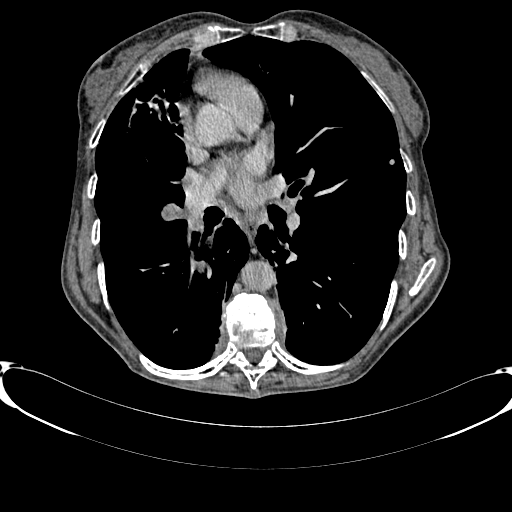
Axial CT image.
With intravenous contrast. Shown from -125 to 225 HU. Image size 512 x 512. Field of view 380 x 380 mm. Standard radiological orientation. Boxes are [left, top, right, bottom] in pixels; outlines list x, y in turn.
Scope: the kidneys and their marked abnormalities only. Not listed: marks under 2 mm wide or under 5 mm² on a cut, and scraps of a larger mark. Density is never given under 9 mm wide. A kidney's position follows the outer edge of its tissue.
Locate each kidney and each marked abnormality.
This slice is about 9 cm above the level of the kidneys and shows no kidney.